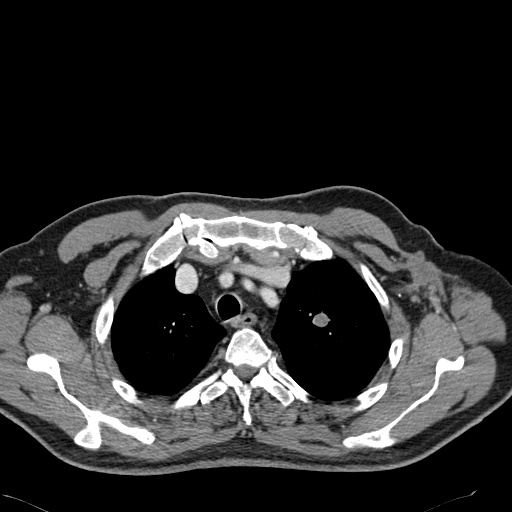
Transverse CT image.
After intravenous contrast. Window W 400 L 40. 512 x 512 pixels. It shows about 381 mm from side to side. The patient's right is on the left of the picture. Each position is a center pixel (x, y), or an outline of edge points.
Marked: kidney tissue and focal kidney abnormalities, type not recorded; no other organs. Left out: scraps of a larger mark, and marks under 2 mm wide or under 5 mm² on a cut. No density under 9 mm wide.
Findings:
This slice is about 21 cm above the level of the kidneys and shows no kidney.